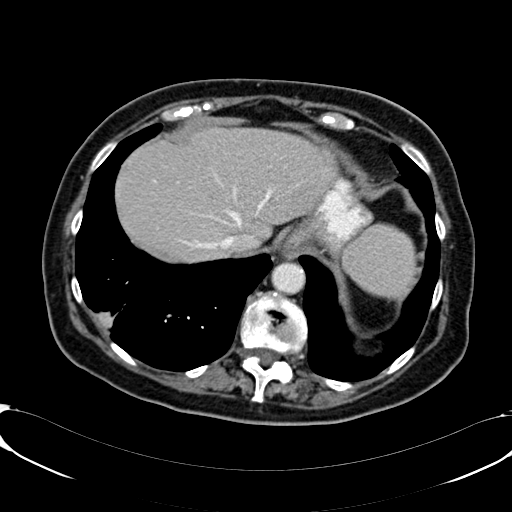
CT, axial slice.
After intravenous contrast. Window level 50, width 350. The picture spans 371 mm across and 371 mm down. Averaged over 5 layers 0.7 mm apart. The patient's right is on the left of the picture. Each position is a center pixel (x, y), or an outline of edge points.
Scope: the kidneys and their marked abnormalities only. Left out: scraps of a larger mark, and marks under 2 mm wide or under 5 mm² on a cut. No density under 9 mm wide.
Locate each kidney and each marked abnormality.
No kidney is on this slice, which lies less than 3 cm above the level of the kidneys.